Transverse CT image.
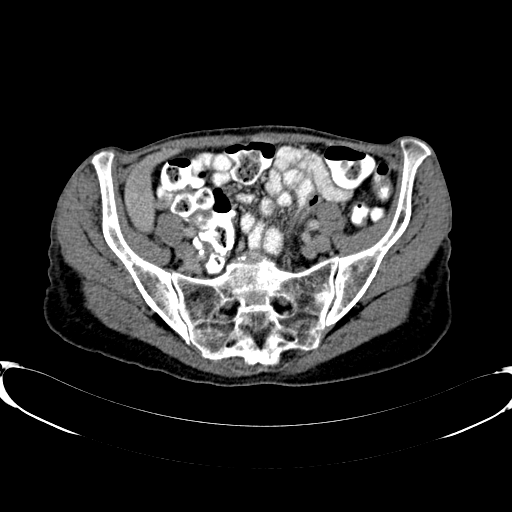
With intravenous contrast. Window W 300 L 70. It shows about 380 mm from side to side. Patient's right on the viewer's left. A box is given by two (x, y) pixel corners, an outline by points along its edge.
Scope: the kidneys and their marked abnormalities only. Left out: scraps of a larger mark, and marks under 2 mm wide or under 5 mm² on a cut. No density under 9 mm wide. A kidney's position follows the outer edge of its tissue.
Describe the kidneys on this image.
This slice is about 7 cm below the level of the kidneys and shows no kidney.